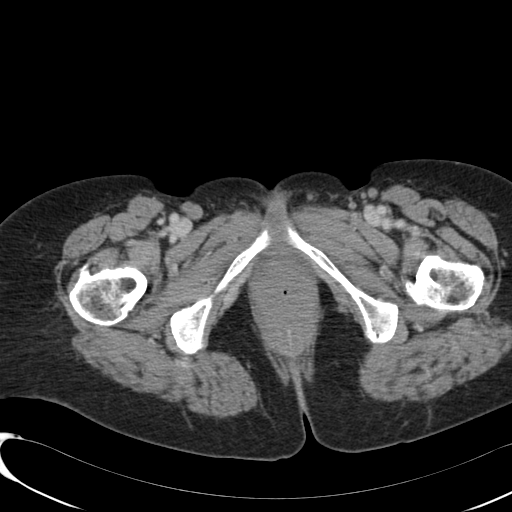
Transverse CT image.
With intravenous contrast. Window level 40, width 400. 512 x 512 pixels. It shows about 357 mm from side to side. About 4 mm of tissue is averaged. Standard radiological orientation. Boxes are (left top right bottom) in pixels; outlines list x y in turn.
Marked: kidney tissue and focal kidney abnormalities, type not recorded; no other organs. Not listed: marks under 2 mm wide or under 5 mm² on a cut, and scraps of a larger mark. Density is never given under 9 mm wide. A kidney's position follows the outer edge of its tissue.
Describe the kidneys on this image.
No kidney is on this slice, which lies about 21 cm below the level of the kidneys.